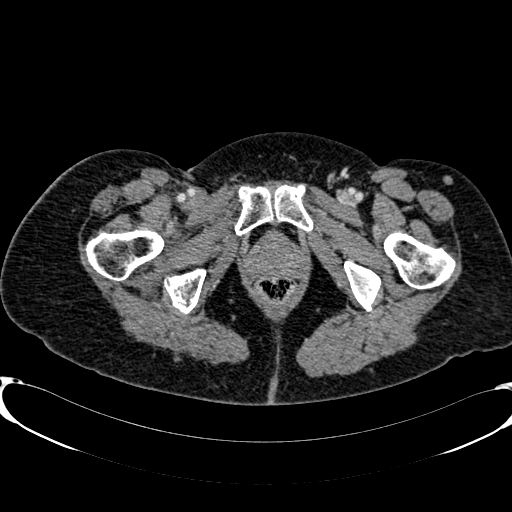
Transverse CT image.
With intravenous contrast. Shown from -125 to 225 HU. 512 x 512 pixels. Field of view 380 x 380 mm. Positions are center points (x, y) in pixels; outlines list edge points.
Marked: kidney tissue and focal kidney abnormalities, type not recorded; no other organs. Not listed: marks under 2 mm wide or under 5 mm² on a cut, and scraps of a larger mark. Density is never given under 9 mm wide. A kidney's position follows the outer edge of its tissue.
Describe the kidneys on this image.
The slice lies below the level of the kidneys, by roughly 18 cm; no kidney tissue is cut.